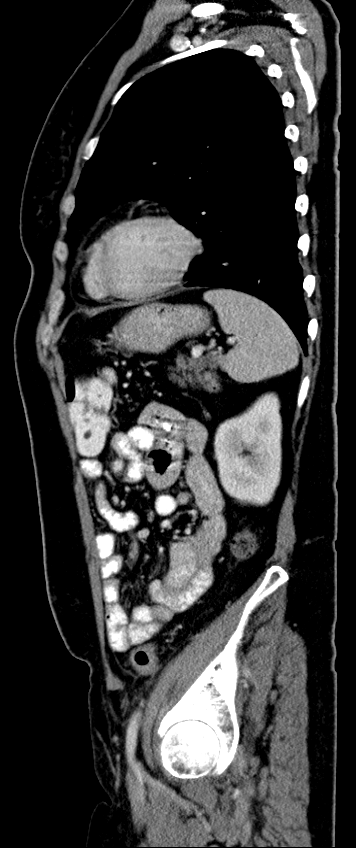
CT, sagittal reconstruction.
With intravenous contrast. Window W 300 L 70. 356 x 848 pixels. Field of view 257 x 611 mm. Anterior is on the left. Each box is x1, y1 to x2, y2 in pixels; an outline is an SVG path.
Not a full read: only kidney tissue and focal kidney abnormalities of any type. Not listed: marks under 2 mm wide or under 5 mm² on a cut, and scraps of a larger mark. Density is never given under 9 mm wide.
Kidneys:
Left kidney tissue: outline M268 393L274 394L279 399L280 402L279 411L282 422V472L279 480V485L275 491L272 500L269 503L262 506H257L254 504H241L227 493L220 481L218 464L215 457L214 437L218 428L223 422L246 411L257 400Z.